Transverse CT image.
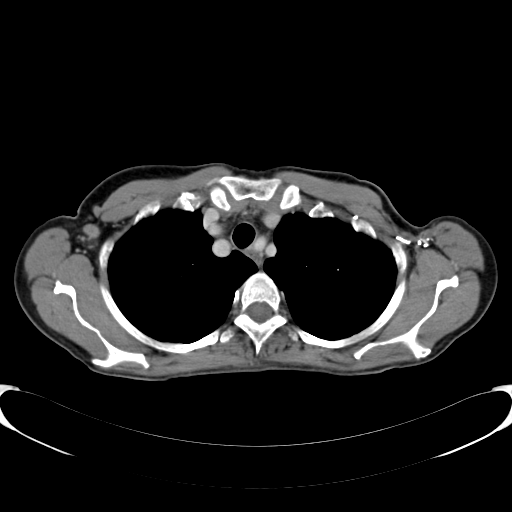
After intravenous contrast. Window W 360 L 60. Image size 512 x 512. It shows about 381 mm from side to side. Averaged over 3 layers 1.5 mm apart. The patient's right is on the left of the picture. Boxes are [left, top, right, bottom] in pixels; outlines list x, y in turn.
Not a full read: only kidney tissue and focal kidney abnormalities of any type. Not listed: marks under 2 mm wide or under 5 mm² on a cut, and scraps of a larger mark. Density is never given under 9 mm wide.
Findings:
No kidney is on this slice, which lies roughly 21 cm above the level of the kidneys.